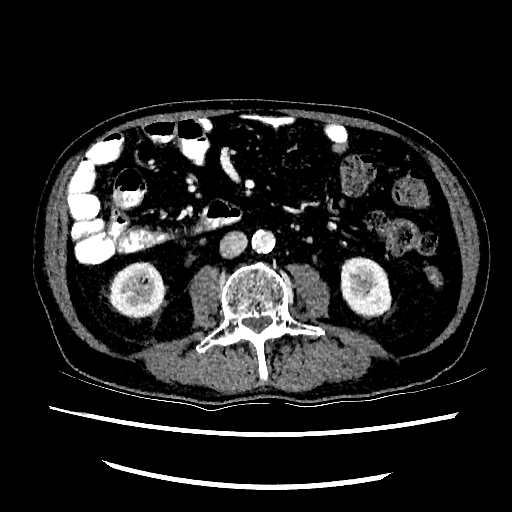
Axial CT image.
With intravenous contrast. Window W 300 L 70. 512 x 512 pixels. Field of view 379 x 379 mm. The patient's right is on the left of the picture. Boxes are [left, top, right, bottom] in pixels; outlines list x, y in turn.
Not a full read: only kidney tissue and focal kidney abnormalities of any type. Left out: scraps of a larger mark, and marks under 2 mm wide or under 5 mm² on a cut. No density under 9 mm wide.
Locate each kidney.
Right kidney tissue: outline [136, 262, 151, 263, 158, 270, 159, 275, 162, 278, 163, 285, 165, 286, 165, 297, 163, 298, 163, 304, 161, 308, 154, 315, 146, 317, 131, 317, 123, 315, 121, 312, 116, 311, 113, 308, 111, 298, 109, 296, 111, 295, 111, 286, 115, 277, 127, 266], cut through its lower pole. Left kidney tissue: outline [353, 257, 373, 259, 385, 270, 386, 275, 388, 276, 390, 294, 392, 295, 392, 304, 390, 305, 388, 312, 383, 313, 380, 316, 359, 315, 358, 313, 353, 311, 349, 307, 349, 305, 344, 301, 342, 290, 340, 289, 340, 273, 342, 272, 342, 266, 344, 261, 346, 259]; the slice crosses its lower pole.
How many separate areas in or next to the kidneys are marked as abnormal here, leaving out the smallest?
None.
No focal abnormality is marked in either kidney on this image.